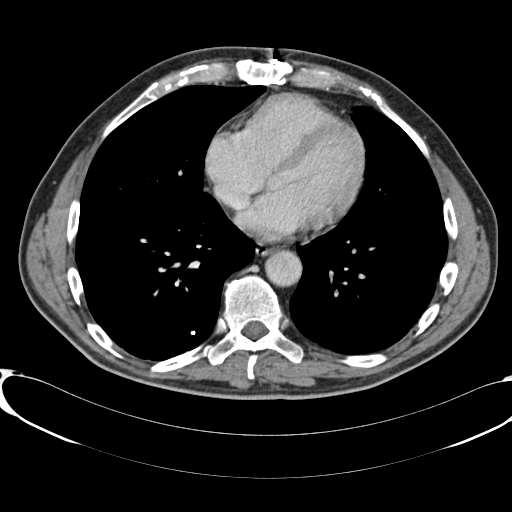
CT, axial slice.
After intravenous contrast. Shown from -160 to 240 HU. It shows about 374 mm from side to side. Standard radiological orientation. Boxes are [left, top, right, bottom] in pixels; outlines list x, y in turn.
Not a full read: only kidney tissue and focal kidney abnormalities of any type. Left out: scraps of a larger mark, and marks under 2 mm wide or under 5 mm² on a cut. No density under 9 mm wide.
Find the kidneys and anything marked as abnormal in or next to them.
This slice is roughly 9 cm above the level of the kidneys and shows no kidney.